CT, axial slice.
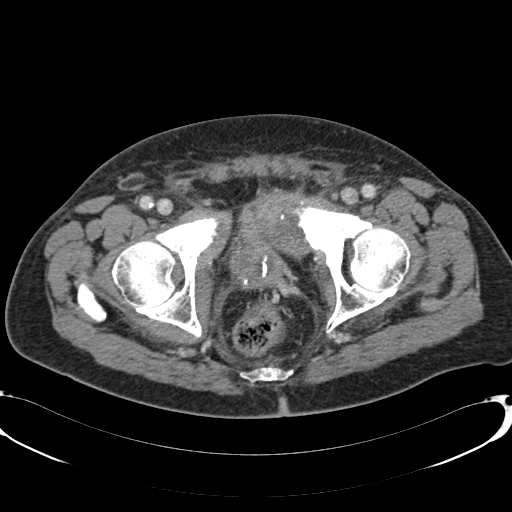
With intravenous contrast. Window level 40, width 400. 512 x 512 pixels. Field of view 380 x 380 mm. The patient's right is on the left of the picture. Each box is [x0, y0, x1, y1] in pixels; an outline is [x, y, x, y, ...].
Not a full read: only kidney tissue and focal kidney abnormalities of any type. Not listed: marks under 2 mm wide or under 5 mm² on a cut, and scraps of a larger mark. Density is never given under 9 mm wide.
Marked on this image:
No kidney is on this slice, which lies roughly 17 cm below the level of the kidneys.